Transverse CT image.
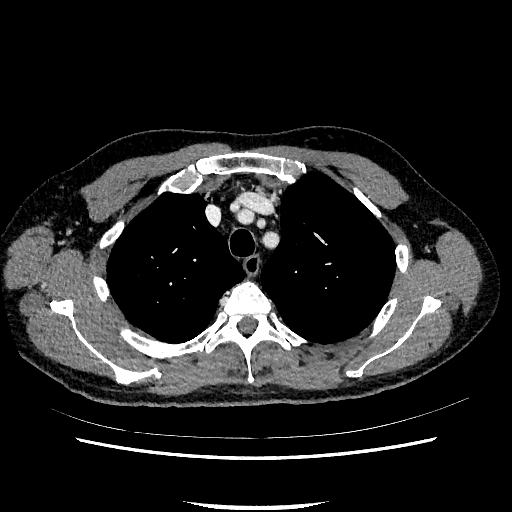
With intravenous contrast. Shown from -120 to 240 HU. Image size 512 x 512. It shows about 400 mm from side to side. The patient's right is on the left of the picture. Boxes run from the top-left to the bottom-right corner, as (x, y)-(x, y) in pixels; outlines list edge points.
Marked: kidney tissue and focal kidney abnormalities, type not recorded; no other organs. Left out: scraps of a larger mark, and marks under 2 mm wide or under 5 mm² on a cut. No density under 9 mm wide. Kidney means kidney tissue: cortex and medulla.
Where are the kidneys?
This slice is roughly 22 cm above the level of the kidneys and shows no kidney.
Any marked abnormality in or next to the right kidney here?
No.
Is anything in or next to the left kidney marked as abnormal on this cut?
No.